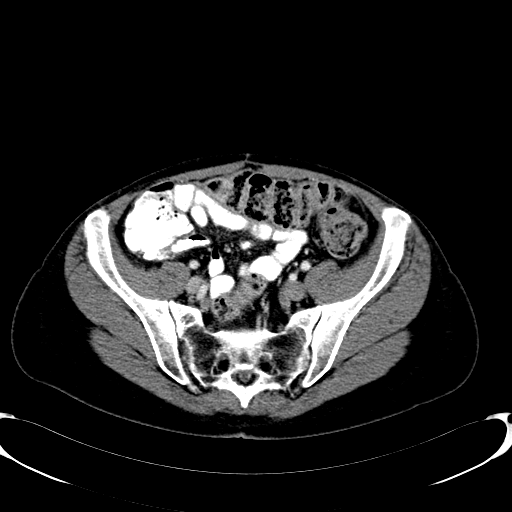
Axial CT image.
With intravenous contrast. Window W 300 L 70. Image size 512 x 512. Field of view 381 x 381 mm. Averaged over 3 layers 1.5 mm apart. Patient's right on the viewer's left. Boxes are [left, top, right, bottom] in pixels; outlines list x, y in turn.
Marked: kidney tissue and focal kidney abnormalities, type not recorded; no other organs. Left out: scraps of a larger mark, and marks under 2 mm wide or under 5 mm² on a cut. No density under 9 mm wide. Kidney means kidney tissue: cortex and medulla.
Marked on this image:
The slice lies below the level of the kidneys, by roughly 9 cm; no kidney tissue is cut.